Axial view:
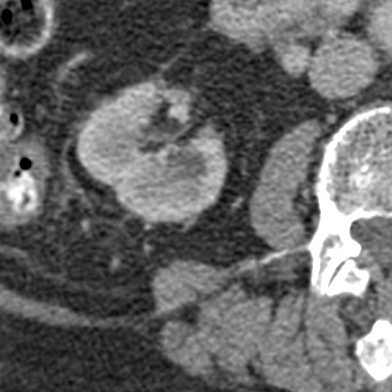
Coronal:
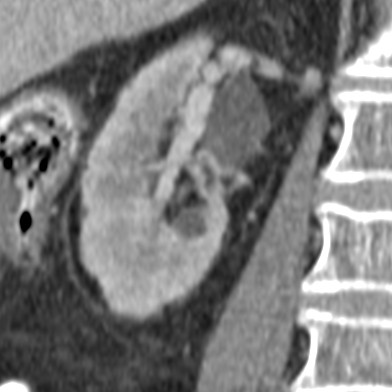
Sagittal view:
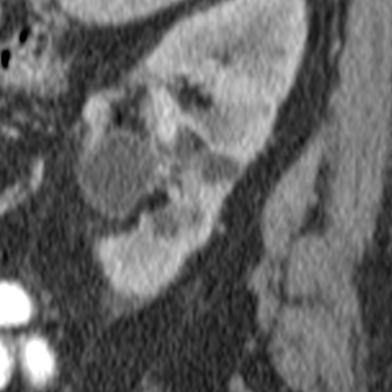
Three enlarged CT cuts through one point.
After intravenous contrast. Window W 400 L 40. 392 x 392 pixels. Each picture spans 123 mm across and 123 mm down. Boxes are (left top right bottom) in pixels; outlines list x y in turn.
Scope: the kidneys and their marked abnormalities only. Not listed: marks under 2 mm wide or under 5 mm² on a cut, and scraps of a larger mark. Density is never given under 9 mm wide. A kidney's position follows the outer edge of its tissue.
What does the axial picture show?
Right kidney tissue: outline (146 82 152 83 152 86 158 92 167 93 167 100 163 101 160 104 159 111 150 117 149 123 144 128 144 136 139 139 144 142 144 147 149 152 153 154 163 152 169 144 184 141 192 136 193 132 201 129 213 129 219 140 224 142 224 152 227 157 227 173 224 177 224 182 219 185 216 200 210 206 202 209 198 216 188 221 147 221 142 216 137 216 121 202 121 197 117 191 107 188 104 183 89 175 85 166 80 161 80 137 88 116 91 116 100 107 101 103 111 98 116 98 122 90 135 85 142 85).
0.7 x 0.5 cm abnormality of the right kidney, anterior part, at (148 73 169 95). The right kidney has an abnormality of 1.0 x 0.7 cm, medial part, outline (183 154 196 154 200 157 203 157 206 160 206 165 209 170 208 175 189 175 188 172 183 167 181 167 178 162 178 158 180 155).
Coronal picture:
Right kidney tissue: outline (194 35 205 36 210 41 210 49 180 108 168 124 165 149 161 158 163 175 158 211 161 216 171 217 176 210 193 202 199 196 205 196 212 200 220 200 223 203 227 215 227 229 224 240 219 245 211 267 204 274 197 288 186 299 179 301 171 308 165 309 155 318 148 320 126 319 120 317 111 309 97 280 87 269 81 257 80 231 84 217 82 182 87 172 88 156 99 140 101 132 120 96 138 71 178 41 188 39).
Right renal abnormality, at (177 61 194 71); under 5 mm on this cut. 0.9 x 0.7 cm abnormality of the right kidney, medial part, outline (193 213 198 213 204 218 206 223 205 230 198 237 183 237 180 232 180 225).
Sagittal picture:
Right kidney tissue: outline (219 0 303 0 306 4 306 46 296 67 293 81 276 109 273 124 251 163 244 170 240 170 236 158 230 155 219 155 213 151 204 151 199 157 201 172 206 183 223 184 228 180 237 181 234 191 224 199 224 207 217 220 217 227 213 236 200 251 196 252 183 265 176 278 170 281 164 289 143 299 130 299 114 290 108 280 100 261 100 243 109 234 119 232 137 222 139 215 145 209 153 207 169 196 173 182 181 172 208 116 208 103 202 84 197 79 185 80 178 83 165 82 151 72 151 52 165 32 182 17 190 12 199 11 206 3).
The right kidney has an abnormality of 0.9 x 0.8 cm, outline (162 213 170 213 175 218 176 235 174 237 156 237 153 235 154 224 159 215). 0.6 x 0.4 cm abnormality of the right kidney, at (189 207 205 228). 1.4 x 1.2 cm abnormality of the right kidney, mid portion, outline (203 151 214 151 220 155 231 155 236 157 239 163 239 178 229 180 224 184 205 183 201 173 201 164 199 160 199 156).
Axial (176 152 211 177), coronal (178 211 208 239) and sagittal (151 211 178 239) show the same abnormality: right kidney, medial part, at the junction of the lower pole and mid portion, transverse 10 mm, AP 7 mm, craniocaudal 8 mm.